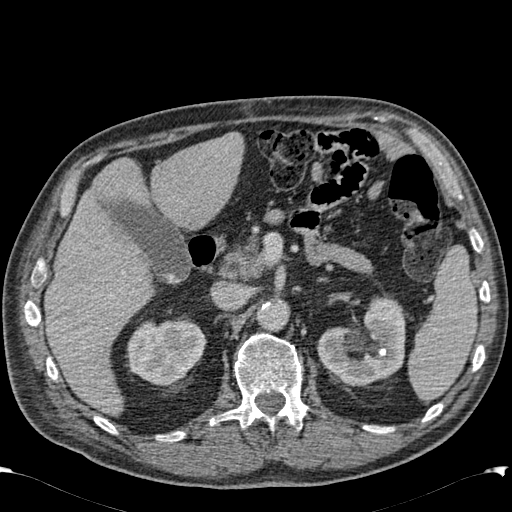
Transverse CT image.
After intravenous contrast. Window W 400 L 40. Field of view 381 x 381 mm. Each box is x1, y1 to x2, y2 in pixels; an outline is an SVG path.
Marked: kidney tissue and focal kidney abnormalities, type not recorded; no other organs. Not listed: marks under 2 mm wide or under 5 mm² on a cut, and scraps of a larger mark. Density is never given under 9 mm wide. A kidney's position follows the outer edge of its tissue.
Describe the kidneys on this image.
Right kidney tissue: outline M180 321H189L197 325L203 331L205 336V346L200 355V359L192 369L178 381L166 385L149 384L151 383L141 379L129 368V344L142 326L162 324L165 322L178 323Z, cut through its upper pole. Left kidney tissue: outline M378 298H388L394 301L400 307L404 314L405 354L403 364L398 371L385 379H379L368 385L347 384L322 363L318 349L320 338L325 331L332 328H341L346 332V336L343 341L345 350H344L351 357L359 358L362 360L375 358L378 355L379 346L368 333L364 324V318L370 305Z.
No focal lesion is recorded in either kidney on this cut.